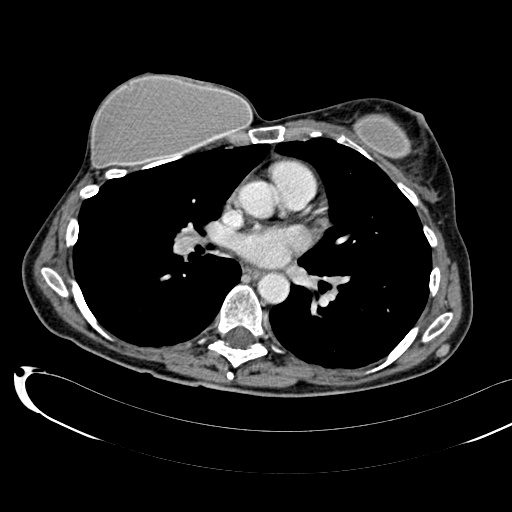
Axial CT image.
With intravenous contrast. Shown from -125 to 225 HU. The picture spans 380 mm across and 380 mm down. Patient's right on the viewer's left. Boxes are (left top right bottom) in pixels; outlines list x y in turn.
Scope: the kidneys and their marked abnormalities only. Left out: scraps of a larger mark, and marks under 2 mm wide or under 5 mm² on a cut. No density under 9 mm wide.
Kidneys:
No kidney is on this slice, which lies roughly 11 cm above the level of the kidneys.